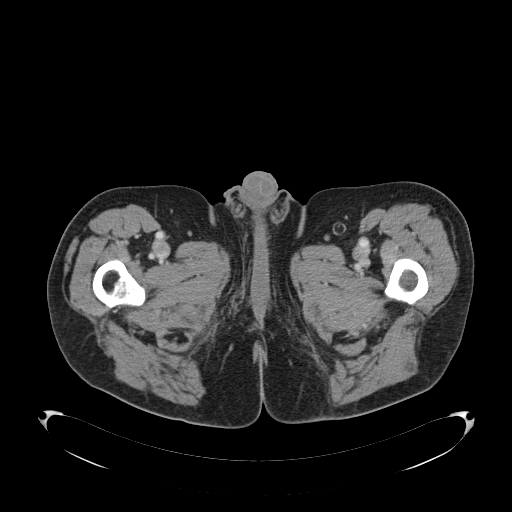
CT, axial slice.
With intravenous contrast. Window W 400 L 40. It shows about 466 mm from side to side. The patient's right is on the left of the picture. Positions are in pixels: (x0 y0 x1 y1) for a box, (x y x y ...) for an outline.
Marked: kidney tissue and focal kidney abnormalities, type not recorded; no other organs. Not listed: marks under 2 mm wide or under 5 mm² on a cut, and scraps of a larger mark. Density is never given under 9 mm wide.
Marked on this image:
This slice is roughly 29 cm below the level of the kidneys and shows no kidney.